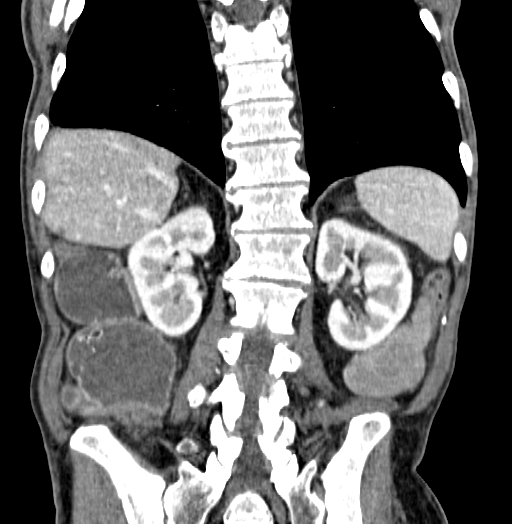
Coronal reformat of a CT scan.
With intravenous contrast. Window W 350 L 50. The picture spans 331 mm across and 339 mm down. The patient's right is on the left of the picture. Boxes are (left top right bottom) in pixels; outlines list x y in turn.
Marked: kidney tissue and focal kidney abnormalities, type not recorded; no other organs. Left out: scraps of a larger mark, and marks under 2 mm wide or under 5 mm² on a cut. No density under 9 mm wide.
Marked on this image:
The right renal parenchyma is at (127 209 216 338). Left kidney tissue: (313 218 414 352).
No focal abnormality is marked in either kidney on this image.